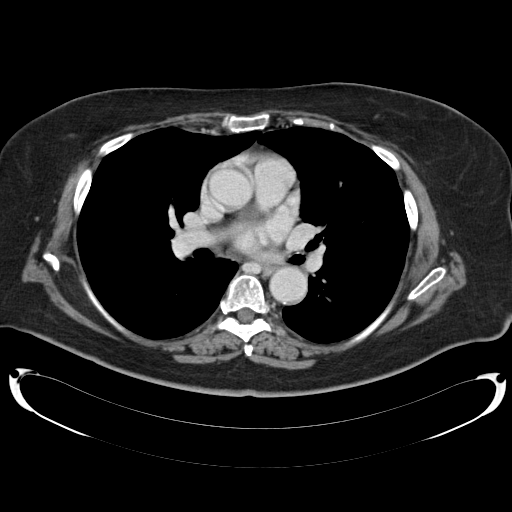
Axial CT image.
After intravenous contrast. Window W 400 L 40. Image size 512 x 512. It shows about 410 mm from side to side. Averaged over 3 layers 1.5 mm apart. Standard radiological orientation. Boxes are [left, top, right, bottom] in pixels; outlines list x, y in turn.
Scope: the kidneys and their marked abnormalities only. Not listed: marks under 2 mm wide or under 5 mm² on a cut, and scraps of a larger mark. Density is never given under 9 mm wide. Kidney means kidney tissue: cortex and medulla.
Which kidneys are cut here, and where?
This slice is about 19 cm above the level of the kidney and shows no kidney.
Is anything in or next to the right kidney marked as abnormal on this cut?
No.
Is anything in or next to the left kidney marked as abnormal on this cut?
No.